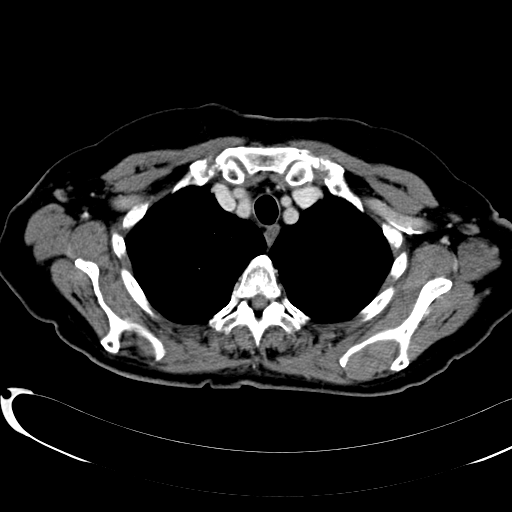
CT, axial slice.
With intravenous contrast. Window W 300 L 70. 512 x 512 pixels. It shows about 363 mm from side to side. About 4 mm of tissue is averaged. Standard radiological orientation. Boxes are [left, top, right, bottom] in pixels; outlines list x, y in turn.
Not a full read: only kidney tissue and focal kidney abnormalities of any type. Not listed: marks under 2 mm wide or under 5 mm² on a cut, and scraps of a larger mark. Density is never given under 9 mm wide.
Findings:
The slice lies above the level of the kidneys, by about 22 cm; no kidney tissue is cut.